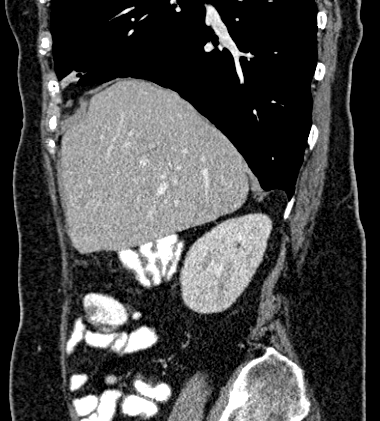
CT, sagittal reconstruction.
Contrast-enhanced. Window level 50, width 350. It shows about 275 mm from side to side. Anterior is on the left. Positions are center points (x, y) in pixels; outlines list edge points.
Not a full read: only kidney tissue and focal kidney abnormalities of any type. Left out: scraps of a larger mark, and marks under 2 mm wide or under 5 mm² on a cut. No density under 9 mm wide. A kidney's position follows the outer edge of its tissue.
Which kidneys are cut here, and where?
Right kidney tissue: outline (248, 213) (264, 214) (270, 217) (270, 222) (273, 225) (267, 243) (266, 250) (259, 267) (253, 275) (249, 285) (232, 306) (220, 313) (205, 315) (196, 314) (192, 309) (185, 305) (181, 291) (181, 273) (184, 265) (184, 260) (188, 254) (188, 251) (194, 241) (225, 220).
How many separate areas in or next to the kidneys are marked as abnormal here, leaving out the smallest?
None.
No abnormality is recorded in the right kidney on this cut.